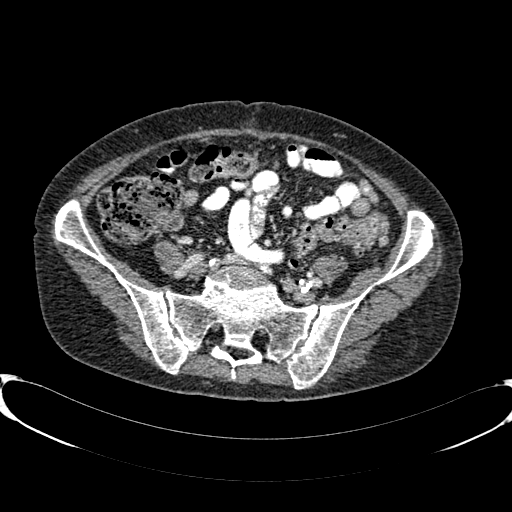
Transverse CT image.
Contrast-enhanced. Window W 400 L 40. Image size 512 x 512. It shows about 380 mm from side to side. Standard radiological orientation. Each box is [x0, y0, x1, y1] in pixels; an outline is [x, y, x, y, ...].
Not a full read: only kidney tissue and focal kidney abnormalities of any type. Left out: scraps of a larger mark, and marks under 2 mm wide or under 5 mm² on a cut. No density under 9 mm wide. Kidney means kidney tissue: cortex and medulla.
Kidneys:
The slice lies below the level of the kidney, by roughly 3 cm; no kidney tissue is cut.